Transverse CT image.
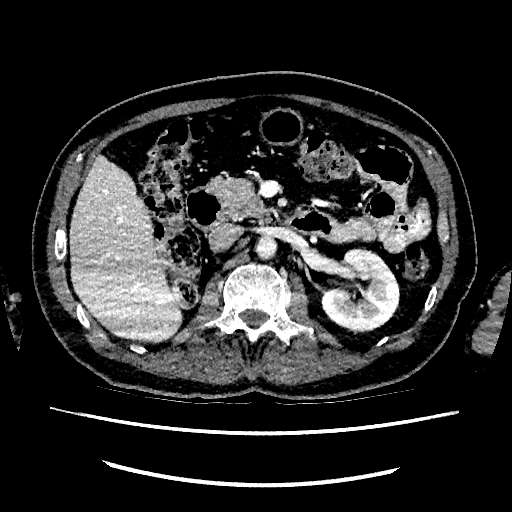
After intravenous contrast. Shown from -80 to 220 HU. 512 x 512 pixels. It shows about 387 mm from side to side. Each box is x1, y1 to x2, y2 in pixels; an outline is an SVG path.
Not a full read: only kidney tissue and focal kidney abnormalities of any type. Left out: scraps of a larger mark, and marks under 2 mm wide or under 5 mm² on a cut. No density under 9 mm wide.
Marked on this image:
The right kidney is absent. Left kidney x1=319 y1=247 x2=401 y2=333, cut through its mid portion.
No focal abnormality is marked in the left kidney on this image.